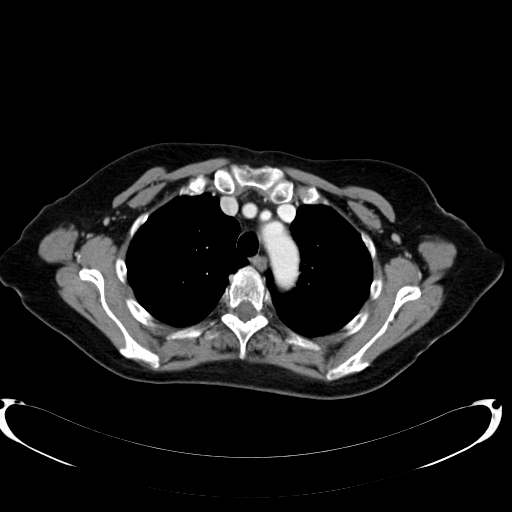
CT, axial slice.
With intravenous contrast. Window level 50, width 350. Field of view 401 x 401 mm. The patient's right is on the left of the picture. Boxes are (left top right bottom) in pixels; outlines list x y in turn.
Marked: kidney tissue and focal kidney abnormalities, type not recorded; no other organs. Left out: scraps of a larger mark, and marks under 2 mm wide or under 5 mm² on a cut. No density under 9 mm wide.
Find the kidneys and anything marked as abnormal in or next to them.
This slice is roughly 19 cm above the level of the kidneys and shows no kidney.